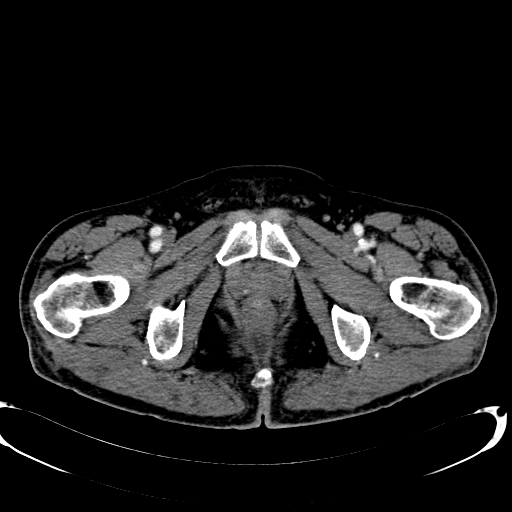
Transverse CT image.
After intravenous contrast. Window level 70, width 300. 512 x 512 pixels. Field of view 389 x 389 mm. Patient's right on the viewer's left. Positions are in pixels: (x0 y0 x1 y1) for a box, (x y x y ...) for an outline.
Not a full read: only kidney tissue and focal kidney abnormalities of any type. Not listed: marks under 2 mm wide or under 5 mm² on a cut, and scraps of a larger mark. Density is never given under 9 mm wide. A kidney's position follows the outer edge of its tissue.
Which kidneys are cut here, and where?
This slice is about 20 cm below the level of the kidney and shows no kidney.
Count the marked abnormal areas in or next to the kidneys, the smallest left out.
None.